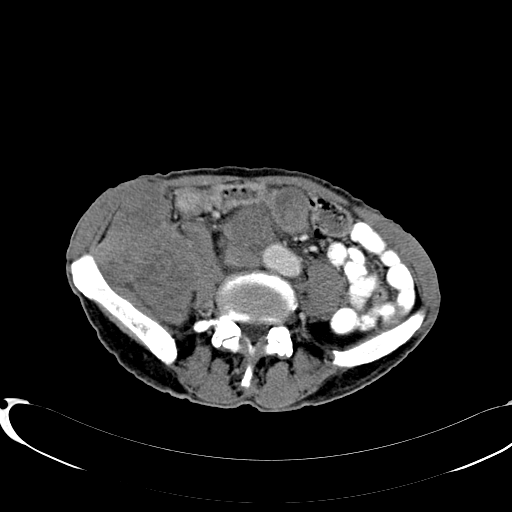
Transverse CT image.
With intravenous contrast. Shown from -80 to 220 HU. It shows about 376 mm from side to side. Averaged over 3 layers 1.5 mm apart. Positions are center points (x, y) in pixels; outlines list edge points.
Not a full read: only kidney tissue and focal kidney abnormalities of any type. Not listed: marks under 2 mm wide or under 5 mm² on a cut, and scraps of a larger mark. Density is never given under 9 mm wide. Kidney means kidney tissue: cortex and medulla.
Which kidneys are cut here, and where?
The slice lies below the level of the kidneys, by about 5 cm; no kidney tissue is cut.
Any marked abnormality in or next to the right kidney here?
No.
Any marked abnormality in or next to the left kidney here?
No.